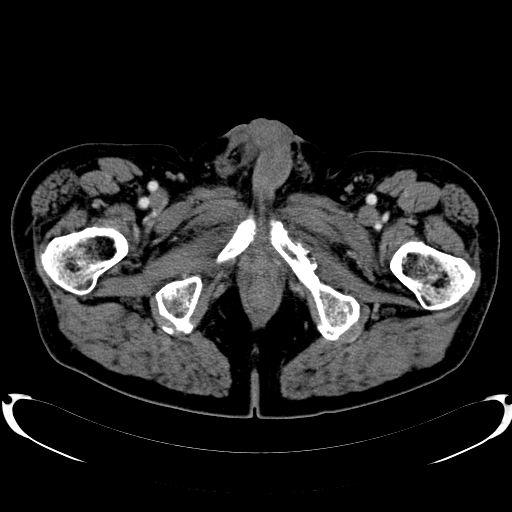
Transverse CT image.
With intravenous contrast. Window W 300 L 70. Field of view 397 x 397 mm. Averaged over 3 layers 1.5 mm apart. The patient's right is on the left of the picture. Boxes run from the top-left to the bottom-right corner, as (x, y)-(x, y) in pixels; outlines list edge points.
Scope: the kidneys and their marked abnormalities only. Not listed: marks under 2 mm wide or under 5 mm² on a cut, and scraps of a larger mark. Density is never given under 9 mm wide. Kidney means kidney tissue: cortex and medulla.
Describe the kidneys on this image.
This slice is roughly 21 cm below the level of the kidneys and shows no kidney.